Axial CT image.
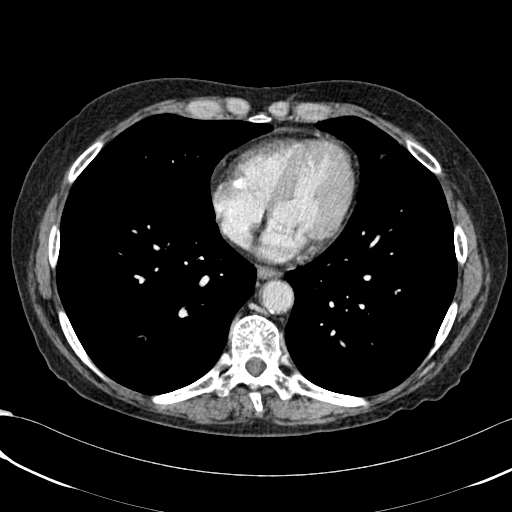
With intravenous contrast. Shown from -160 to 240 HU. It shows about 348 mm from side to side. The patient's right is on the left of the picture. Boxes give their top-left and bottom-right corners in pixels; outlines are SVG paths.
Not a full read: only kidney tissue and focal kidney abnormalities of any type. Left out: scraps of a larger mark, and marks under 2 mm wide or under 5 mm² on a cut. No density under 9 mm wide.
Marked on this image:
The slice lies above the level of the kidneys, by roughly 9 cm; no kidney tissue is cut.